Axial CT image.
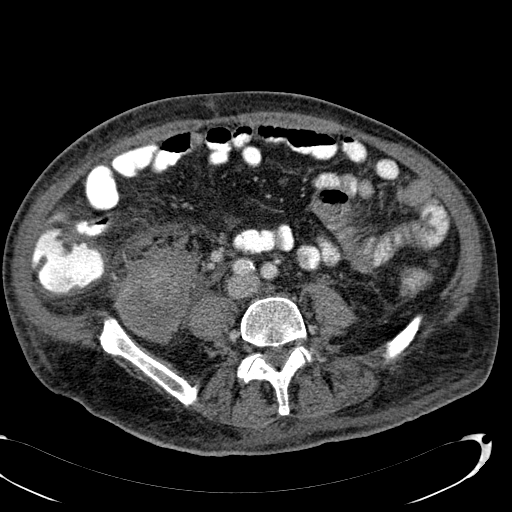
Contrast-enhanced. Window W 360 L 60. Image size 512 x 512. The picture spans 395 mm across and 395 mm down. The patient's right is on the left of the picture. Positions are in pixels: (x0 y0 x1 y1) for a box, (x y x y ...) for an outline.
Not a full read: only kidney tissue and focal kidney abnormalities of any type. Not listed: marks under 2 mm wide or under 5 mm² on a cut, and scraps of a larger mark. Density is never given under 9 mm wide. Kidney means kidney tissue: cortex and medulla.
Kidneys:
On the right, this cut meets only the lesion; it joins the kidney tissue on other slices. The left kidney is not seen on this cut.
Lesion of the right kidney, 95 by 65 mm, outline (158 224 182 224 187 227 190 233 190 238 185 245 185 248 190 254 196 257 199 268 192 295 192 302 186 318 176 333 174 339 166 346 159 346 149 341 140 339 131 334 119 320 114 309 114 301 110 292 110 285 112 282 121 278 126 273 126 269 129 263 135 260 141 261 141 258 145 253 145 251 143 249 139 252 133 250 131 246 131 237 145 229); about 40 HU inside.